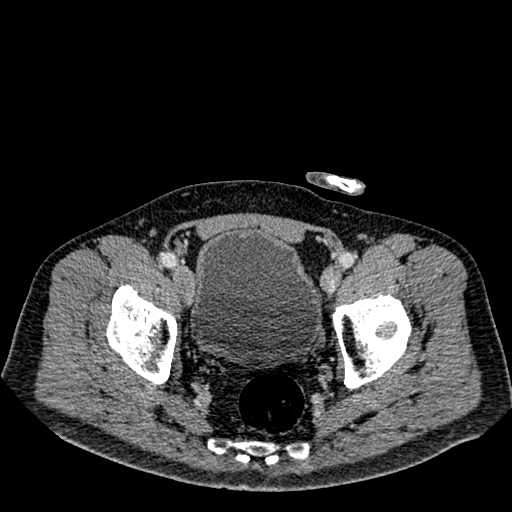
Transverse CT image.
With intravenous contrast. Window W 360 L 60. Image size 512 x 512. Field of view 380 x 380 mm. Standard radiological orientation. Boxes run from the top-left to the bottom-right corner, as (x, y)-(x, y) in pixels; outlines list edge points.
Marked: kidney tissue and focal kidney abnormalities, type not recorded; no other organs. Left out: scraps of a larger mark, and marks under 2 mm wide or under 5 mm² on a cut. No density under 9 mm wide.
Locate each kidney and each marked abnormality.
No kidney is on this slice, which lies about 13 cm below the level of the kidney.